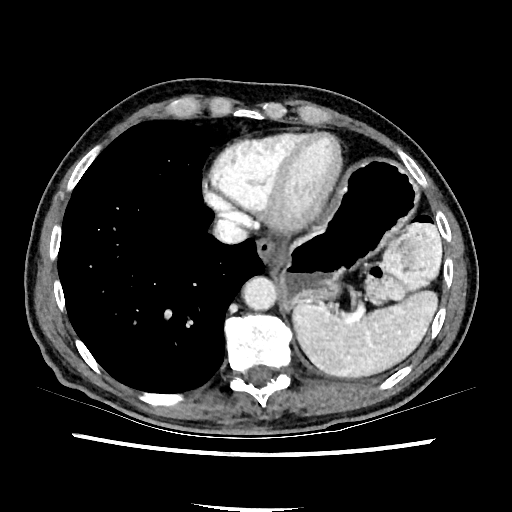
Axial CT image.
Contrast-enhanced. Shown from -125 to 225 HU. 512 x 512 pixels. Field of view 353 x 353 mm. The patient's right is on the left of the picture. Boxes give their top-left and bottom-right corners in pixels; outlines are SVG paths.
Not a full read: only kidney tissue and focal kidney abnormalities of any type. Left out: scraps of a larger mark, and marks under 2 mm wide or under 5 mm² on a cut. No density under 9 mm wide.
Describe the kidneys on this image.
This slice is roughly 3 cm above the level of the kidneys and shows no kidney.